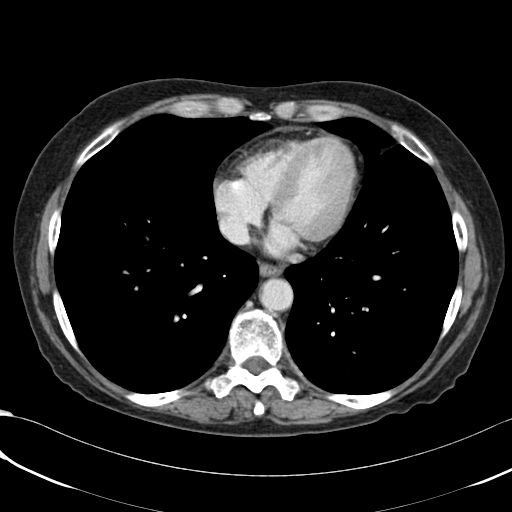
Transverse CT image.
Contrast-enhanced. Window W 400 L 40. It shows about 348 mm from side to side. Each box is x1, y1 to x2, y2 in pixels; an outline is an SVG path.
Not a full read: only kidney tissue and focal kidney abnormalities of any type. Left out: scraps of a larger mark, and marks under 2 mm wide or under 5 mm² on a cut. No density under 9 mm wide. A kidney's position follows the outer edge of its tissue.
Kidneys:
No kidney is on this slice, which lies about 8 cm above the level of the kidneys.